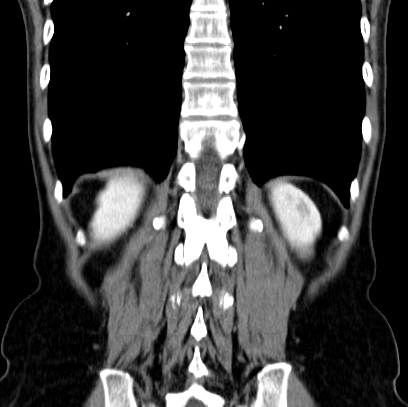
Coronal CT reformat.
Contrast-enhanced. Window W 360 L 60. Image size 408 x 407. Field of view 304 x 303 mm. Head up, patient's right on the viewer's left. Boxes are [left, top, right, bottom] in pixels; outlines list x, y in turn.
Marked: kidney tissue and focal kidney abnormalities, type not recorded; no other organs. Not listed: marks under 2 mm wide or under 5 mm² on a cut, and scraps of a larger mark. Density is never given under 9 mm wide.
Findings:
Right kidney tissue: outline [118, 177, 121, 179, 135, 179, 141, 183, 144, 187, 144, 196, 137, 214, 122, 233, 117, 238, 106, 244, 96, 244, 91, 237, 90, 233, 95, 211, 98, 206, 98, 198, 101, 192, 105, 189, 110, 181]. Left kidney tissue: outline [280, 180, 286, 180, 305, 192, 316, 205, 320, 213, 320, 232, 315, 239, 314, 243, 308, 249, 299, 249, 292, 245, 286, 239, 274, 210, 272, 203, 272, 189, 274, 184].
No lesion is recorded in either kidney on this cut.